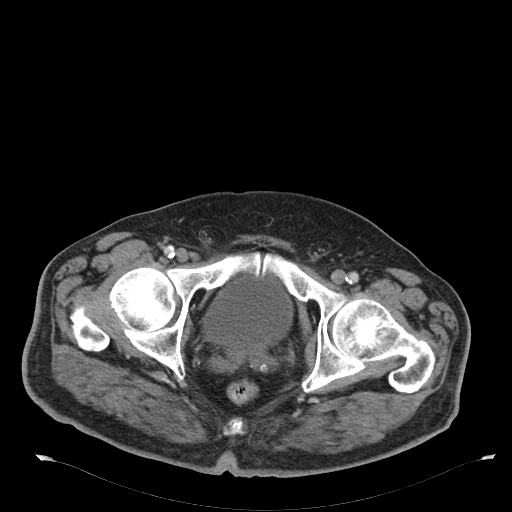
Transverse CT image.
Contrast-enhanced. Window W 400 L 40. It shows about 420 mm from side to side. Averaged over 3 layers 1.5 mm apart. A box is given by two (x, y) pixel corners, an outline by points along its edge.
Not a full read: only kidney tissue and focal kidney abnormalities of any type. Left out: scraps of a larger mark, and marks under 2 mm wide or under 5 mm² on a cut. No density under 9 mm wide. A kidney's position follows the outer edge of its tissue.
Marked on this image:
The slice lies below the level of the kidneys, by about 20 cm; no kidney tissue is cut.